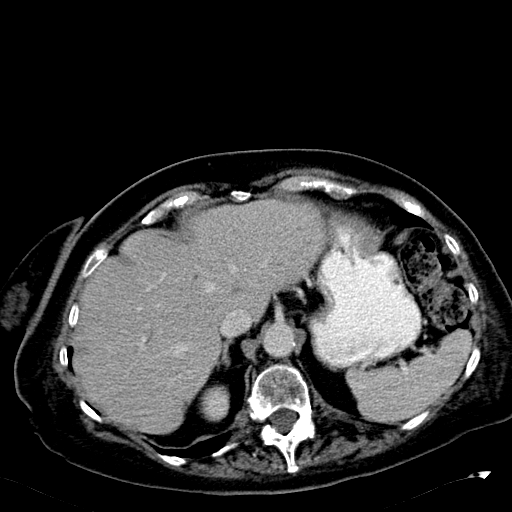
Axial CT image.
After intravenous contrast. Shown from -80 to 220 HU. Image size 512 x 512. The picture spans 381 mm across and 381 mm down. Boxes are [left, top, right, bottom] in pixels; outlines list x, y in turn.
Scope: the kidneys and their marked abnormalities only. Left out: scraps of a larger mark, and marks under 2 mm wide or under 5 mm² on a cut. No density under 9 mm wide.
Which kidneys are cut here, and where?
Right kidney tissue: outline [216, 387, 223, 387, 226, 389, 229, 397, 229, 410, 227, 414, 221, 419, 211, 420, 203, 414, 201, 410, 201, 401, 208, 390]; the slice crosses its upper pole. The left kidney is not seen on this cut.
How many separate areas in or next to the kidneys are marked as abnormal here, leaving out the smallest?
None.
No focal lesion is recorded in the right kidney on this cut.